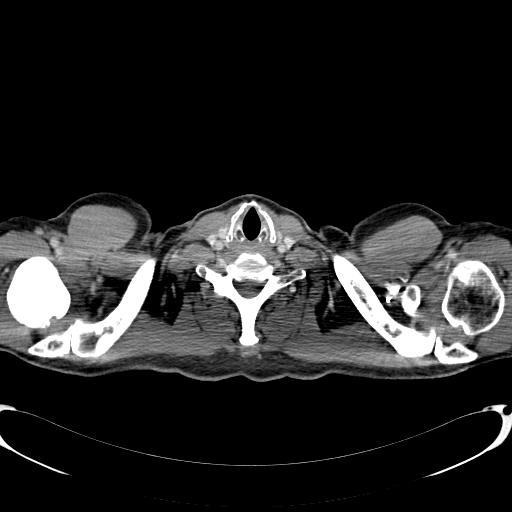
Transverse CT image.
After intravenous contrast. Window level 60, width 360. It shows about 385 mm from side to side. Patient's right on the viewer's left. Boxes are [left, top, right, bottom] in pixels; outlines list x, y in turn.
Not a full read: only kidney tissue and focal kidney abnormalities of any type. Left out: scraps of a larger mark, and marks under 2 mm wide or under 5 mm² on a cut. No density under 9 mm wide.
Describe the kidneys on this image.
This slice is about 33 cm above the level of the kidneys and shows no kidney.